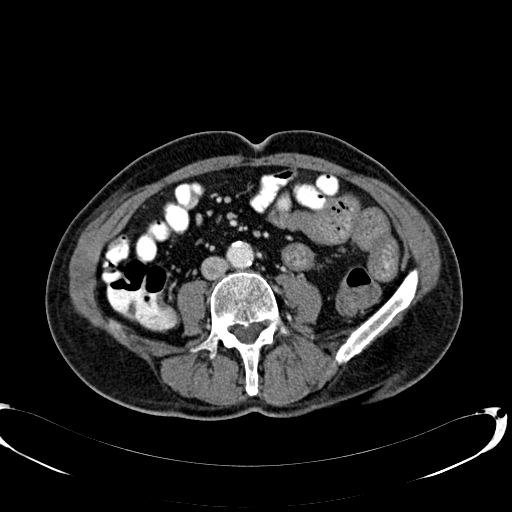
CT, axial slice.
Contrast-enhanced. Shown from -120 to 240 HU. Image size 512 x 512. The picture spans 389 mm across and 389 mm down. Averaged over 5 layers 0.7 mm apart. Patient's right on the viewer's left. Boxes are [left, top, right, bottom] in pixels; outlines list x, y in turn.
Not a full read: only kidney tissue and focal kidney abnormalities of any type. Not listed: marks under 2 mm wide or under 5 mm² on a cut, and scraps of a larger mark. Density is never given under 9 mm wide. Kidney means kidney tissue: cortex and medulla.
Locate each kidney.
The slice lies below the level of the kidney, by less than 3 cm; no kidney tissue is cut.
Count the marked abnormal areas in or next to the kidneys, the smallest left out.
None.